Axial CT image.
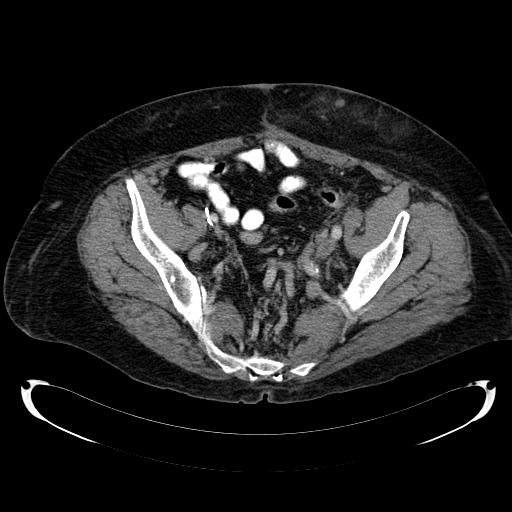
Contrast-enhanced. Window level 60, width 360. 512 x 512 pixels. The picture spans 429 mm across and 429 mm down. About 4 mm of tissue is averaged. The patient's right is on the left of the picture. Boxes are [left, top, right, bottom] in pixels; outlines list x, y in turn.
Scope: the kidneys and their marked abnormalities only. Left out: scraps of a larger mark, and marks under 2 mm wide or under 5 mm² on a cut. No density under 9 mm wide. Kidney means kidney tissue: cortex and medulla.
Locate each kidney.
The slice lies below the level of the kidney, by roughly 11 cm; no kidney tissue is cut.
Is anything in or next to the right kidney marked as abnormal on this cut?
No.
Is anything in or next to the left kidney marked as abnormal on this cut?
No.